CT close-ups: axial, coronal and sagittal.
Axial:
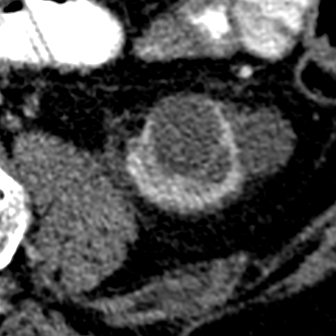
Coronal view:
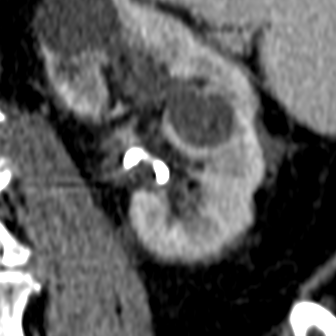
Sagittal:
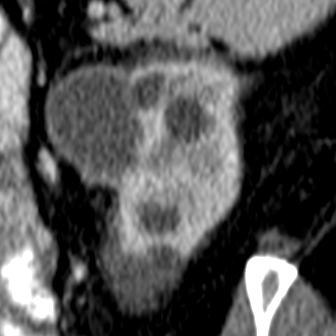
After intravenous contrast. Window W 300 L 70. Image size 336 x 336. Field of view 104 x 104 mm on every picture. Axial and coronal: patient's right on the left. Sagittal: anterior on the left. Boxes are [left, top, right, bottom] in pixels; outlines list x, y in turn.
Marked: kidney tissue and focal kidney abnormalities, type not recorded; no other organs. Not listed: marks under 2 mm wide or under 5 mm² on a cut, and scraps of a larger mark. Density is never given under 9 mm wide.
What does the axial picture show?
Left kidney tissue: outline [208, 95, 221, 100, 223, 103, 221, 111, 229, 119, 232, 133, 238, 146, 238, 156, 243, 164, 248, 185, 240, 193, 226, 191, 218, 199, 218, 207, 207, 213, 177, 213, 144, 202, 132, 187, 132, 182, 129, 179, 129, 168, 126, 162, 127, 144, 135, 133, 141, 116, 144, 113, 149, 114, 149, 120, 151, 122, 149, 140, 152, 145, 152, 151, 162, 166, 178, 177, 188, 177, 198, 183, 219, 183, 226, 176, 229, 167, 229, 157, 224, 149, 224, 141, 221, 137, 221, 126, 218, 123, 218, 118, 206, 100]; the slice crosses its lower pole.
The left kidney has an abnormality of 32 mm, anterior part, outline [180, 94, 192, 94, 207, 100, 213, 112, 218, 117, 218, 122, 221, 125, 221, 136, 224, 140, 224, 148, 229, 156, 229, 168, 226, 177, 220, 183, 197, 183, 187, 177, 177, 177, 161, 166, 152, 152, 152, 146, 149, 141, 149, 128, 151, 126, 149, 108, 163, 97, 176, 97]; average density 20 HU, close to water in density, hypodense to the adjacent parenchyma (95 HU). Abnormality of the left kidney, posterolateral part, 8 mm, at [216, 189, 242, 210]; marked on only a few slices. 28 mm abnormality of the left kidney, outline [225, 102, 231, 105, 240, 105, 243, 108, 252, 111, 261, 108, 276, 108, 277, 112, 282, 114, 290, 122, 296, 134, 296, 149, 288, 165, 279, 174, 262, 180, 259, 183, 246, 182, 246, 174, 238, 157, 238, 147, 235, 143, 229, 120, 221, 112, 221, 106]; average density 15 HU, near water density, lower than the kidney tissue beside it (about 85 HU).
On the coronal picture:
Left kidney tissue: outline [112, 0, 141, 0, 155, 8, 162, 9, 166, 13, 173, 14, 195, 37, 211, 47, 226, 61, 231, 62, 235, 66, 248, 67, 259, 81, 259, 132, 268, 150, 268, 157, 265, 172, 260, 183, 256, 216, 248, 235, 243, 241, 237, 245, 222, 247, 221, 248, 228, 251, 228, 255, 202, 269, 176, 270, 143, 251, 134, 239, 128, 209, 133, 196, 137, 192, 147, 189, 160, 189, 162, 193, 162, 209, 170, 216, 183, 221, 197, 215, 201, 210, 202, 204, 201, 182, 199, 177, 200, 161, 194, 158, 183, 158, 176, 151, 163, 124, 163, 119, 165, 114, 171, 115, 171, 122, 182, 143, 200, 149, 214, 149, 227, 143, 231, 138, 234, 128, 235, 113, 233, 109, 217, 96, 199, 95, 169, 80, 166, 69, 154, 57, 147, 56, 142, 52, 135, 52, 128, 57, 119, 57, 111, 66, 105, 69, 105, 74, 109, 77, 112, 86, 112, 99, 107, 115, 102, 120, 87, 123, 71, 114, 49, 97, 48, 82, 39, 46, 44, 46, 51, 53, 57, 75, 66, 78, 76, 76, 79, 73, 79, 68, 88, 64, 84, 53, 98, 51, 112, 42, 122, 42, 126, 39, 118, 11].
Left renal abnormality, outline [42, 0, 113, 0, 118, 9, 126, 34, 126, 41, 111, 43, 98, 52, 85, 53, 84, 55, 89, 64, 80, 68, 79, 74, 76, 77, 70, 79, 59, 77, 55, 74, 51, 55, 36, 38, 34, 32, 34, 20]; cut off by the picture's edge. The left kidney has an abnormality of 23 mm, outline [180, 90, 195, 91, 200, 95, 218, 96, 233, 108, 235, 112, 234, 129, 228, 143, 215, 149, 198, 149, 188, 144, 180, 143, 171, 123, 171, 113, 169, 110, 172, 93]. Left renal abnormality, lateral lower pole, at point (229, 247); marked on only a few slices.
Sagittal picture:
Left kidney tissue: outline [164, 61, 199, 61, 218, 65, 232, 72, 237, 81, 237, 103, 239, 106, 237, 129, 244, 160, 244, 166, 241, 170, 241, 191, 234, 207, 219, 224, 207, 243, 203, 246, 193, 248, 200, 252, 191, 264, 186, 264, 178, 259, 165, 247, 159, 247, 148, 254, 125, 254, 119, 248, 121, 242, 120, 234, 117, 232, 111, 234, 109, 232, 113, 217, 114, 185, 127, 172, 138, 165, 137, 150, 143, 141, 141, 138, 141, 123, 138, 117, 139, 111, 158, 93, 164, 79, 164, 77, 160, 73, 153, 73, 149, 76, 140, 77, 135, 84, 128, 85, 127, 79, 121, 74, 120, 68, 123, 66, 151, 66].
Abnormality of the left kidney, anterior part, 42 mm, outline [83, 66, 116, 66, 131, 85, 138, 77, 146, 76, 153, 72, 163, 73, 165, 77, 158, 95, 139, 113, 143, 143, 138, 149, 138, 166, 126, 174, 121, 182, 109, 188, 87, 187, 83, 182, 81, 172, 57, 151, 47, 129, 44, 111, 53, 85, 70, 72]. 27 mm abnormality of the left kidney, lower pole, outline [116, 231, 122, 233, 121, 248, 126, 253, 144, 254, 156, 247, 168, 247, 187, 267, 164, 287, 158, 297, 157, 307, 149, 313, 136, 312, 122, 307, 108, 287, 104, 271, 106, 255, 104, 247]. Abnormality of the left kidney, 14 mm, outline [150, 198, 157, 199, 179, 214, 181, 221, 175, 231, 164, 235, 149, 235, 145, 234, 140, 229, 136, 218, 144, 202]. Abnormality of the left kidney, 15 mm, outline [180, 96, 186, 96, 202, 106, 210, 126, 208, 132, 196, 144, 183, 144, 178, 142, 167, 128, 165, 111].